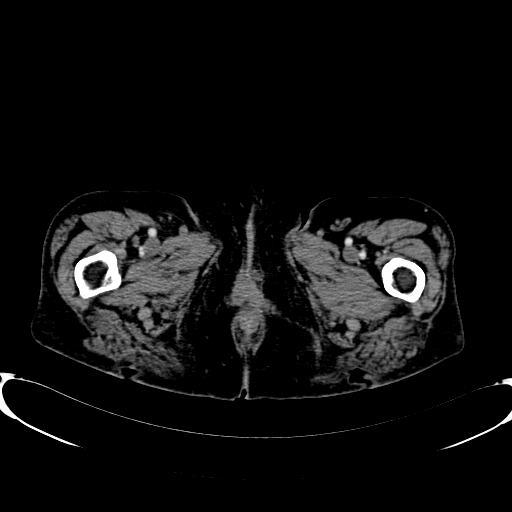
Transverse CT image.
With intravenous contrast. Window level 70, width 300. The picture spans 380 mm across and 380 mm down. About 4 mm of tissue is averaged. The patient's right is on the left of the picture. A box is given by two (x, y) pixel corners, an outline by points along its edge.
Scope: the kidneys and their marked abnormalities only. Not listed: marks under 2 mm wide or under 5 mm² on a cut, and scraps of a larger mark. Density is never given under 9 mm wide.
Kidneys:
This slice is roughly 20 cm below the level of the kidney and shows no kidney.